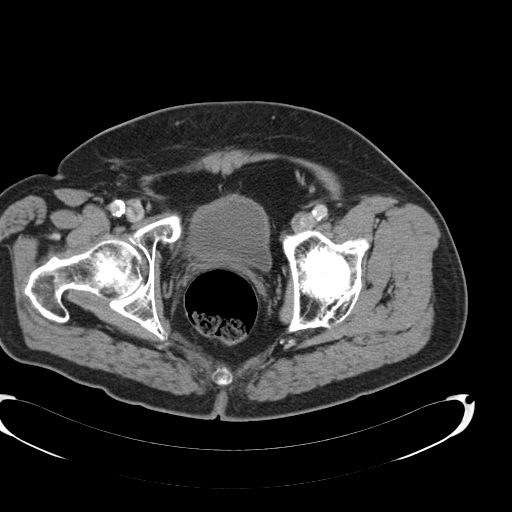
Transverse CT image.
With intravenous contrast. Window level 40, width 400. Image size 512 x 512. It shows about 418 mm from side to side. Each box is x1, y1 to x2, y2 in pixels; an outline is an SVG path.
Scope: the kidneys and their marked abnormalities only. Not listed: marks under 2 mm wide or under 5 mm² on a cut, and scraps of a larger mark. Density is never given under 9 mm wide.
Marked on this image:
No kidney is on this slice, which lies roughly 14 cm below the level of the kidneys.